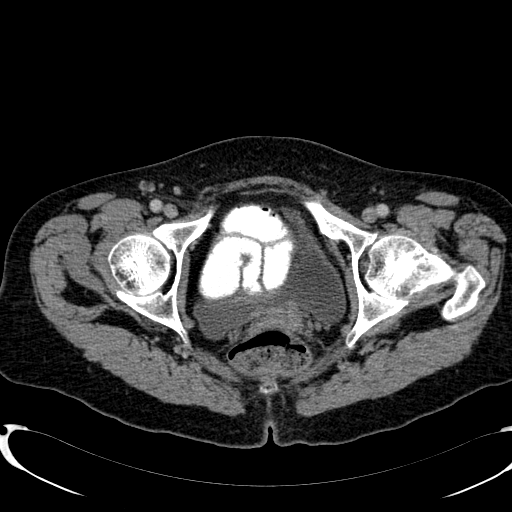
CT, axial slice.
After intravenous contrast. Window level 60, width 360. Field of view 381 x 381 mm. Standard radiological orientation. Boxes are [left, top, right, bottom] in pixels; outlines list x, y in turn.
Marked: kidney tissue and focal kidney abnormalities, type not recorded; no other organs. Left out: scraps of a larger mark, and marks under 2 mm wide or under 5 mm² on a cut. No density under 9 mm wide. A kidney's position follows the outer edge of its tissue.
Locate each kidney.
No kidney is on this slice, which lies about 16 cm below the level of the kidneys.
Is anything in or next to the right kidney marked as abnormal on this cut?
No.
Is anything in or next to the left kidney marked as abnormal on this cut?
No.